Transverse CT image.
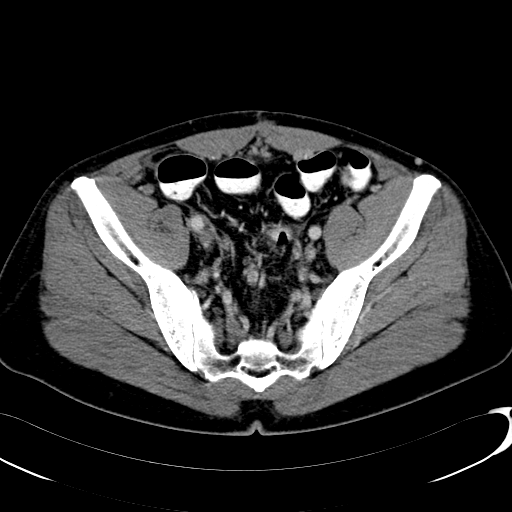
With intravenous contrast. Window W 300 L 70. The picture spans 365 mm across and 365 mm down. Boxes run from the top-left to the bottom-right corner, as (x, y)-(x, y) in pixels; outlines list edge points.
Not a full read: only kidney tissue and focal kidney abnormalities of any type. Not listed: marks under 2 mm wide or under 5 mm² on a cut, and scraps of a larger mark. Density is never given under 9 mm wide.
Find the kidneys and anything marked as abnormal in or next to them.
The slice lies below the level of the kidneys, by roughly 12 cm; no kidney tissue is cut.